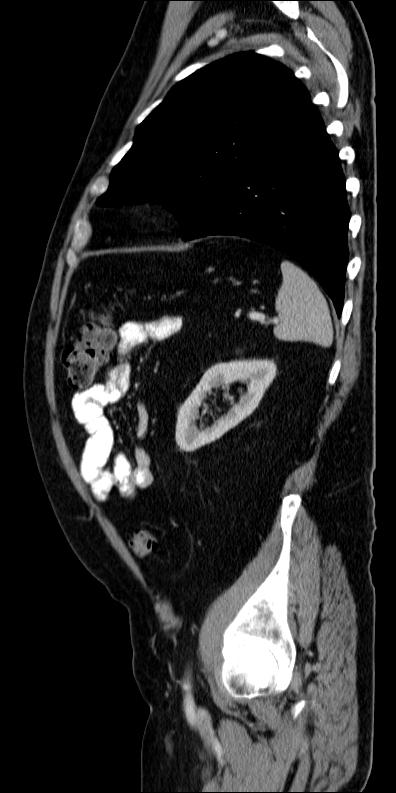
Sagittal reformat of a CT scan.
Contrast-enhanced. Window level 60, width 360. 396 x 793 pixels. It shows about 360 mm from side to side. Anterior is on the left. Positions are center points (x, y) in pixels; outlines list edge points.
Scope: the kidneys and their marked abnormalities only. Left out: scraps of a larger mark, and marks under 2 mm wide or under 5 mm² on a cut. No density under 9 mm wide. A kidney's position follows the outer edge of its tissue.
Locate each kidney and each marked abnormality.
Left kidney tissue: outline (257, 359) (271, 361) (276, 366) (276, 377) (265, 390) (258, 407) (251, 415) (228, 432) (226, 432) (218, 440) (212, 443) (208, 443) (194, 452) (185, 452) (179, 448) (179, 445) (176, 443) (175, 438) (177, 414) (183, 402) (188, 398) (201, 377) (206, 373) (208, 369) (217, 363) (229, 362) (234, 360) (248, 361).
No focal abnormality is recorded in the left kidney on this cut.